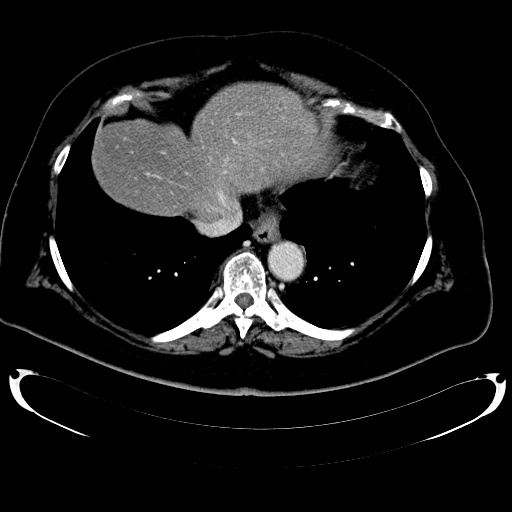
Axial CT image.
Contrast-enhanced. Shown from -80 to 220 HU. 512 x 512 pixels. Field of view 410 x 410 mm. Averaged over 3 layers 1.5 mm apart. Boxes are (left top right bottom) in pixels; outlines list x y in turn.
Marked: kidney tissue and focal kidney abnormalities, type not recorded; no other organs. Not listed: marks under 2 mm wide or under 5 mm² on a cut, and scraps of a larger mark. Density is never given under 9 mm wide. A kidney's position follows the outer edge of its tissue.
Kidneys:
This slice is about 10 cm above the level of the kidney and shows no kidney.